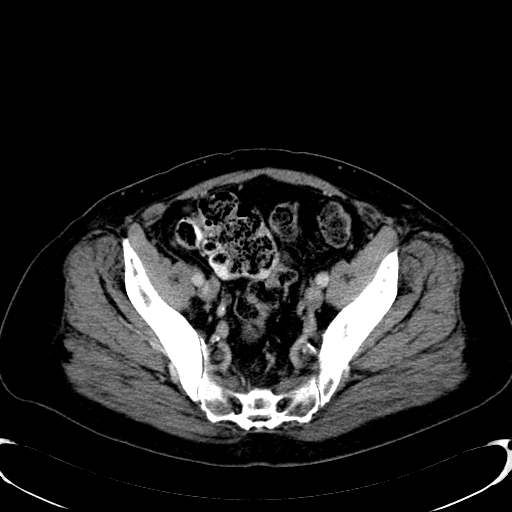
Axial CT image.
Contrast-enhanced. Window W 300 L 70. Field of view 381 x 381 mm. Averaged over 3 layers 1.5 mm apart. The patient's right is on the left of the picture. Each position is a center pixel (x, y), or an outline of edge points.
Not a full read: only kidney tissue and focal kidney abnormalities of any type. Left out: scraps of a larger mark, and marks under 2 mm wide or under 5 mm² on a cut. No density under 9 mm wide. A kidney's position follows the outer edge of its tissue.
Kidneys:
No kidney is on this slice, which lies about 12 cm below the level of the kidneys.